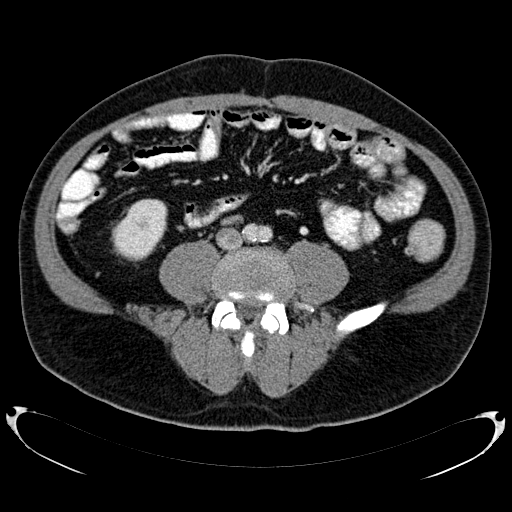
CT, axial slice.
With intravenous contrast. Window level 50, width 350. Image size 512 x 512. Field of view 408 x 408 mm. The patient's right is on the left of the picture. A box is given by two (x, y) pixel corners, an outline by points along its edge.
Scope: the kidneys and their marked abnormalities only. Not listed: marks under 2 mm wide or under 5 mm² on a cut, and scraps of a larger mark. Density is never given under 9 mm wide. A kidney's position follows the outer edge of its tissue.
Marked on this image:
Right kidney tissue: outline (145, 199) (161, 201) (167, 207) (167, 227) (161, 241) (157, 244) (157, 246) (146, 259) (138, 261) (131, 260) (127, 257) (124, 257) (121, 253) (119, 253) (117, 248) (115, 247) (114, 228) (128, 214) (129, 208) (135, 205) (137, 202), at the level of its lower third. No left kidney on this image.
The right kidney shows no marked focal abnormality here.